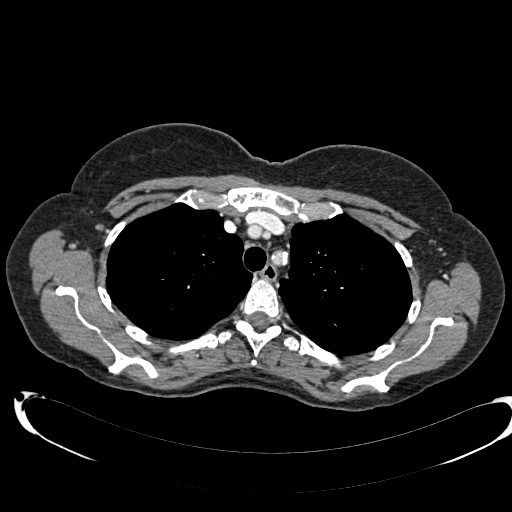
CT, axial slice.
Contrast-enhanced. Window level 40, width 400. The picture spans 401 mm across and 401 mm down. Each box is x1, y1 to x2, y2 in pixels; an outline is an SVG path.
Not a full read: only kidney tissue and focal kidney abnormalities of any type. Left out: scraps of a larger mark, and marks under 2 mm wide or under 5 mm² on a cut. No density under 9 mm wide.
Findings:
This slice is about 22 cm above the level of the kidneys and shows no kidney.